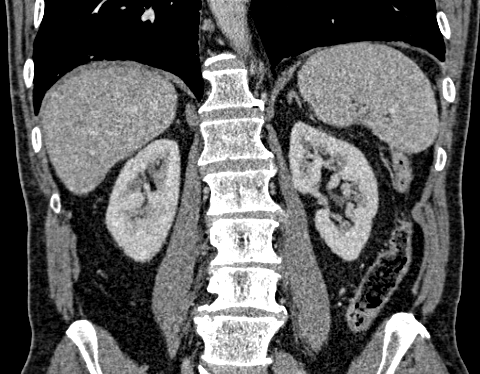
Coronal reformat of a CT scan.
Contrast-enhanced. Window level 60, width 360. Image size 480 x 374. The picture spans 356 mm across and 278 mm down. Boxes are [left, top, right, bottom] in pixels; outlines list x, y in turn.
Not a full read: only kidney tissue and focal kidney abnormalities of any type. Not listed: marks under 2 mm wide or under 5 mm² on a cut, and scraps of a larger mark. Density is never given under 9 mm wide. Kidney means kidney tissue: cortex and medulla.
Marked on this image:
The right renal parenchyma is at [104, 138, 183, 263]. The left renal parenchyma is at [287, 119, 380, 263].
The left kidney shows no marked focal lesion here.